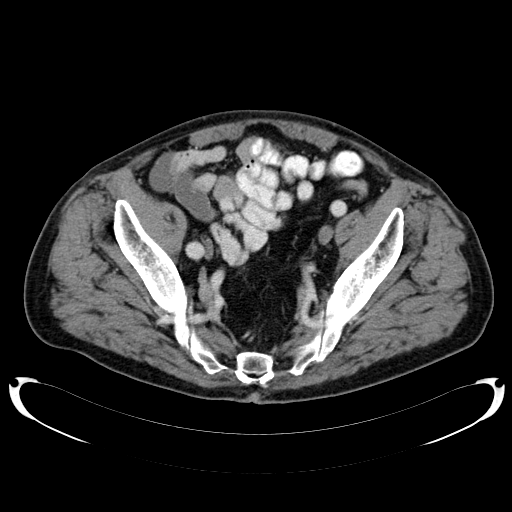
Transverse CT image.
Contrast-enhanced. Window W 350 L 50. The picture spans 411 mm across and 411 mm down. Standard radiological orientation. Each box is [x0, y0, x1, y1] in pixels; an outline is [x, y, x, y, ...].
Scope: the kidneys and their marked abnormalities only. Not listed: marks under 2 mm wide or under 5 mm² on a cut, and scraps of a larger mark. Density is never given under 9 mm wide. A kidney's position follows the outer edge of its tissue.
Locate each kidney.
No kidney is on this slice, which lies about 9 cm below the level of the kidneys.
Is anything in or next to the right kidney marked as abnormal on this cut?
No.
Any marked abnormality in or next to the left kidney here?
No.